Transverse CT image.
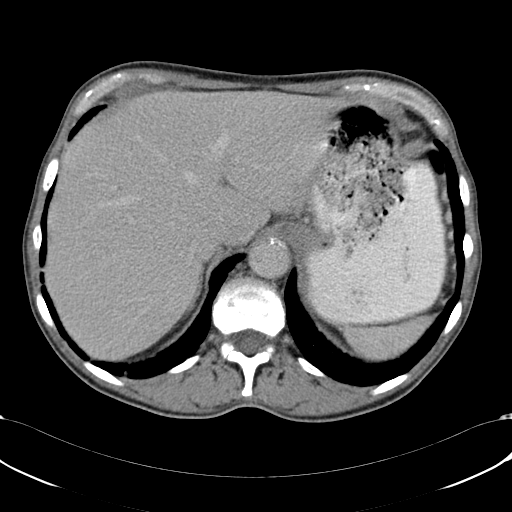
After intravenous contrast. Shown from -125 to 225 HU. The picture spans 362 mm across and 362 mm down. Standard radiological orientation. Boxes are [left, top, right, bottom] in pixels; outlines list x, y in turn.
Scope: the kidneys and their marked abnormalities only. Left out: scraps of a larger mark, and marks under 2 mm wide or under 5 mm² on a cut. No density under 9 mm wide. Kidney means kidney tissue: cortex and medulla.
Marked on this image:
No kidney is on this slice, which lies less than 3 cm above the level of the kidneys.